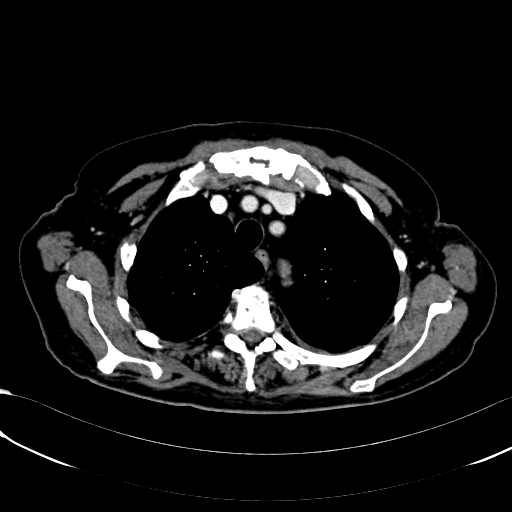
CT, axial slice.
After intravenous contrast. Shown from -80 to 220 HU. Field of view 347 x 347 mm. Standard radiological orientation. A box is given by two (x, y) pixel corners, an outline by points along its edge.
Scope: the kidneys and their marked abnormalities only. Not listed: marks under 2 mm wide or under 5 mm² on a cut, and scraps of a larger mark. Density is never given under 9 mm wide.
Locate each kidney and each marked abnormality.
No kidney is on this slice, which lies about 18 cm above the level of the kidneys.